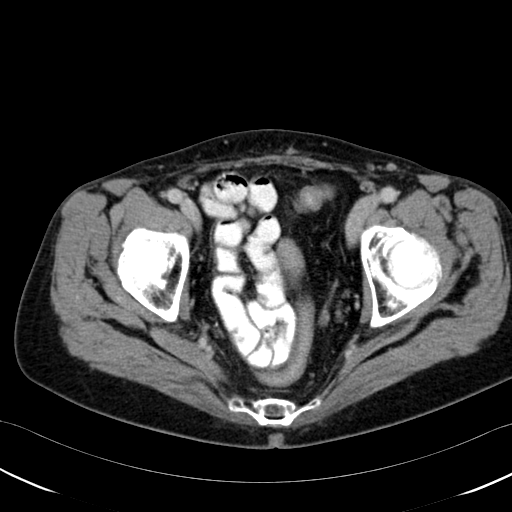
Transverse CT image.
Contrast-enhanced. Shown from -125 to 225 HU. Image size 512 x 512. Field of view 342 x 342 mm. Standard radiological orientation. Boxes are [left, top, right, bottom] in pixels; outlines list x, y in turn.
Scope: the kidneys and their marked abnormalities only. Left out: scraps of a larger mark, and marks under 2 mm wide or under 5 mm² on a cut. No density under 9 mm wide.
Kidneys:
This slice is roughly 12 cm below the level of the kidneys and shows no kidney.